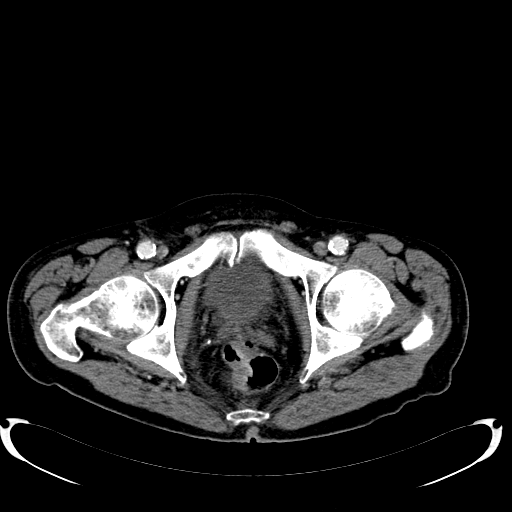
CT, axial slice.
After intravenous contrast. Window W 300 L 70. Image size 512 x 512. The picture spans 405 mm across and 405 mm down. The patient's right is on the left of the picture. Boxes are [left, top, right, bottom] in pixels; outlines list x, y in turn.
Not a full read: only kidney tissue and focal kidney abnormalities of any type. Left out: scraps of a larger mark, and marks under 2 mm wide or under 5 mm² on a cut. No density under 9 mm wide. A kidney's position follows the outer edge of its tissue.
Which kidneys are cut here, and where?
The slice lies below the level of the kidney, by about 16 cm; no kidney tissue is cut.
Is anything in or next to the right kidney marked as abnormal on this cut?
No.
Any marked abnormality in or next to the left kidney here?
No.